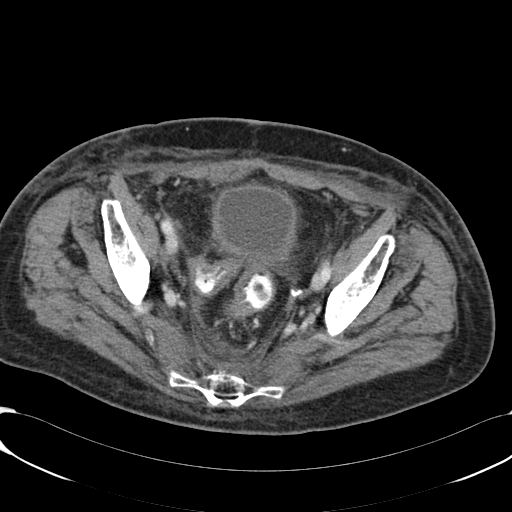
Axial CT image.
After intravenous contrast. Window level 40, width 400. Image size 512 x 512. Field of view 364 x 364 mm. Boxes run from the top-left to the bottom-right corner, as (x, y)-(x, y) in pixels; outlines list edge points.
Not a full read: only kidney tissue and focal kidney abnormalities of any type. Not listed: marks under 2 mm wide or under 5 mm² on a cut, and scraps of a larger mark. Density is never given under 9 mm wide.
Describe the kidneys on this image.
This slice is about 10 cm below the level of the kidneys and shows no kidney.